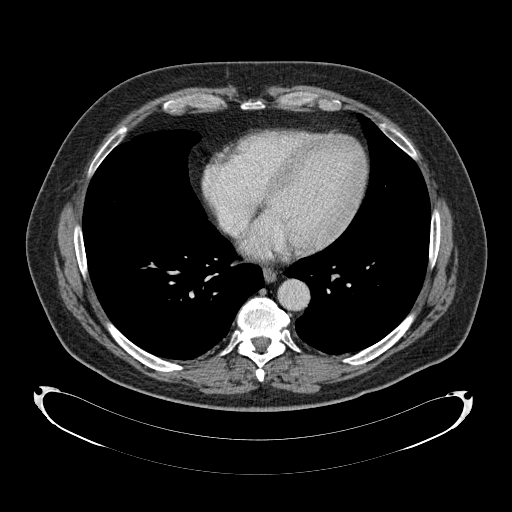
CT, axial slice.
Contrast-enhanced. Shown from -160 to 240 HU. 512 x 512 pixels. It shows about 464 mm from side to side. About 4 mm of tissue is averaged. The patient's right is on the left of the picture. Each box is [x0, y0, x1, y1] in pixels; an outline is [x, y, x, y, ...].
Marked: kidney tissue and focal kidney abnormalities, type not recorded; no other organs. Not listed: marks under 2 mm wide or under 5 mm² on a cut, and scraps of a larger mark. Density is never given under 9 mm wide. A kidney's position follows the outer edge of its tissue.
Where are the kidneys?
No kidney is on this slice, which lies roughly 10 cm above the level of the kidneys.
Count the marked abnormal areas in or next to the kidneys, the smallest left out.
None.